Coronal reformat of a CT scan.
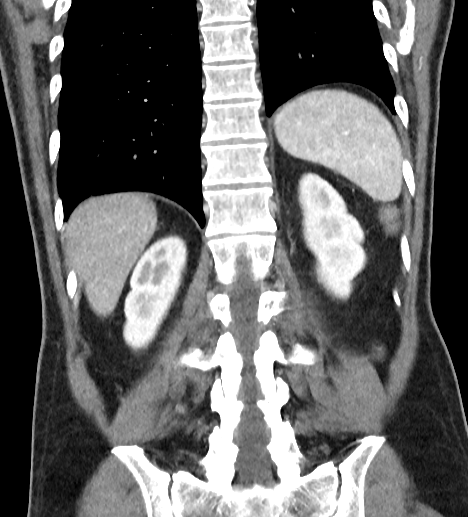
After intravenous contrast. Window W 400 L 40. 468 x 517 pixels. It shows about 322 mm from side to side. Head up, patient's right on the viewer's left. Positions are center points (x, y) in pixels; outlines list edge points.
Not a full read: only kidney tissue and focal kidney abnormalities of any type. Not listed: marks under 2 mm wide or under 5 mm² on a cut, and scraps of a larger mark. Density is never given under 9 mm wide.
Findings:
Right kidney tissue: outline (171, 236) (178, 237) (182, 240) (186, 248) (185, 265) (182, 271) (181, 281) (175, 297) (164, 319) (160, 324) (153, 340) (146, 348) (134, 350) (128, 345) (123, 336) (126, 321) (125, 300) (131, 290) (131, 277) (138, 261) (143, 254) (157, 241). Left kidney tissue: outline (306, 173) (316, 174) (323, 178) (334, 188) (342, 197) (347, 211) (356, 219) (363, 231) (362, 247) (366, 257) (365, 265) (355, 278) (352, 284) (352, 290) (346, 298) (338, 298) (330, 293) (318, 279) (317, 261) (305, 240) (304, 214) (302, 212) (302, 207) (299, 200) (299, 183).
No focal abnormality is recorded in either kidney on this cut.